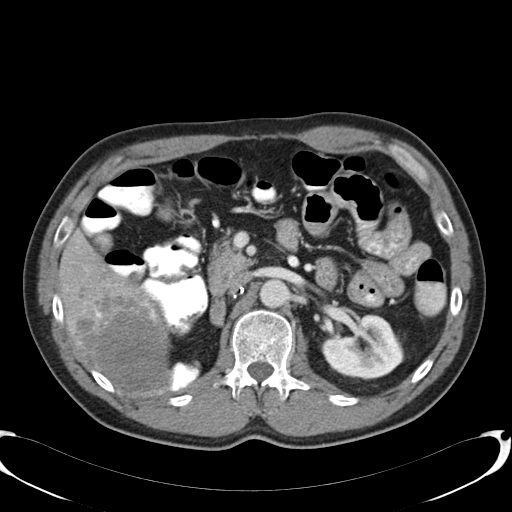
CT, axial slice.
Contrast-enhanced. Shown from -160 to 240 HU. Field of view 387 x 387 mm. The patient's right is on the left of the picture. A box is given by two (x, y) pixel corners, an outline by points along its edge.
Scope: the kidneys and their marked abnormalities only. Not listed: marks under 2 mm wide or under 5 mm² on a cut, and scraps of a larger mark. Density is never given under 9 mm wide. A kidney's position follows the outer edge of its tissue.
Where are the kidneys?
There is no right kidney. The left renal parenchyma is at (321, 313)-(404, 380), cut through its interpolar region.
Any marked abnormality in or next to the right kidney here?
No.
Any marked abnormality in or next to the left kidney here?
None to list on this cut.